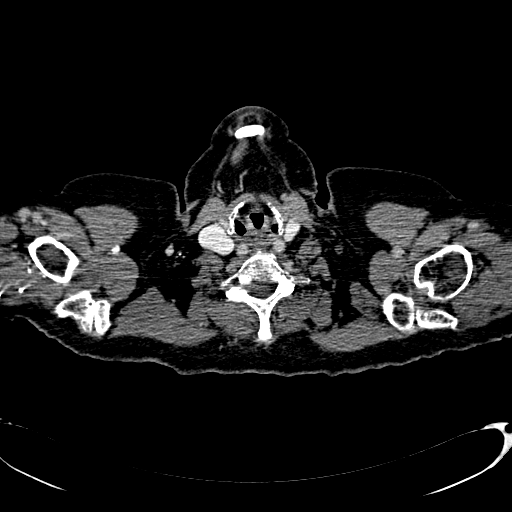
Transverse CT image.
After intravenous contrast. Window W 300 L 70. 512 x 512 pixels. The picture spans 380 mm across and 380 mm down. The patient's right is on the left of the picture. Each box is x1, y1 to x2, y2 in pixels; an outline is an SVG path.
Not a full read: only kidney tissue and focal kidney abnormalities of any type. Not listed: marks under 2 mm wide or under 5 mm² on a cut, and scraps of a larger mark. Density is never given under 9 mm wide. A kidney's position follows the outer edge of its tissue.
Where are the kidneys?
This slice is about 28 cm above the level of the kidneys and shows no kidney.
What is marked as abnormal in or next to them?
None.